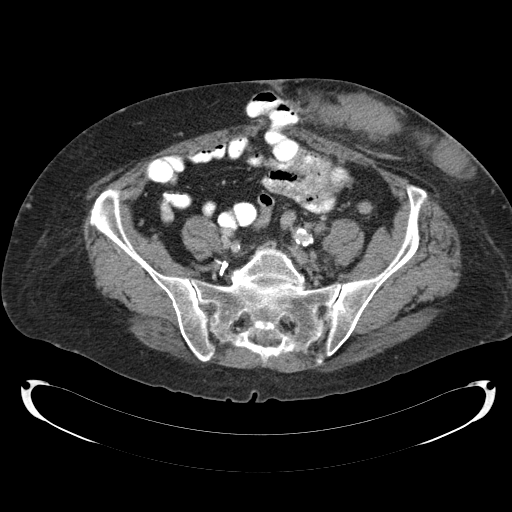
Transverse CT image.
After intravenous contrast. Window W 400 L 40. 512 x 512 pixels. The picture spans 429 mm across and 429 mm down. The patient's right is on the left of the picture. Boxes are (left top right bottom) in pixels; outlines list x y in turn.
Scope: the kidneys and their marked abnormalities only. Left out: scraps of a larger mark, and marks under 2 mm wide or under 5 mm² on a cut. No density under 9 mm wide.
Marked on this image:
No kidney is on this slice, which lies about 8 cm below the level of the kidney.